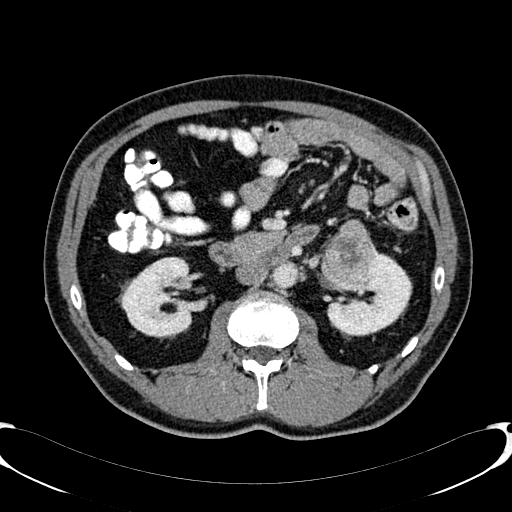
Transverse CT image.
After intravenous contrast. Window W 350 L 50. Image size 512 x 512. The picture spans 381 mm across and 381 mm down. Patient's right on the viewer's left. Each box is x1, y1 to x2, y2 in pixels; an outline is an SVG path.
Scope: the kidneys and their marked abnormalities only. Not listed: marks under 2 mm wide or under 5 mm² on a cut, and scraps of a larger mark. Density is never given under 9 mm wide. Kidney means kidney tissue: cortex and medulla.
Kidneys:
Right kidney tissue: outline M172 257L183 260L185 264L189 267V272L185 275H181L180 277L174 278L168 284H165L161 287L159 292L161 294H165L167 301H165L160 306L159 309L161 312L165 313H174L176 310H187L190 312L192 321L185 331L178 333L177 335L165 337L146 335L130 325L123 308L122 296L126 289L129 287V285L132 283L134 278L141 273L146 267L159 261L160 259Z, cut through its mid portion. Left kidney tissue: outline M368 233L378 250L383 255L391 258L409 275L411 282V295L406 308L393 323L371 334L351 335L339 330L329 321L328 306L333 302L343 304H350L359 301H366L369 303L370 302L369 298L374 293L371 291H361L366 284L367 273L369 269L368 262L373 258L375 250L373 247L374 245L371 243L367 236Z; the slice crosses its mid portion.
- 53 mm focal lesion of the left kidney, anteromedial part, outline M354 220H359L362 222L367 235L375 249L373 259L368 263L369 270L367 274V281L365 287L361 290L350 291L337 288L329 281L321 270V254L331 236L336 233L343 224Z; about 85 HU inside, hypodense to the adjacent parenchyma (155 HU).
The right kidney shows no marked focal lesion here.